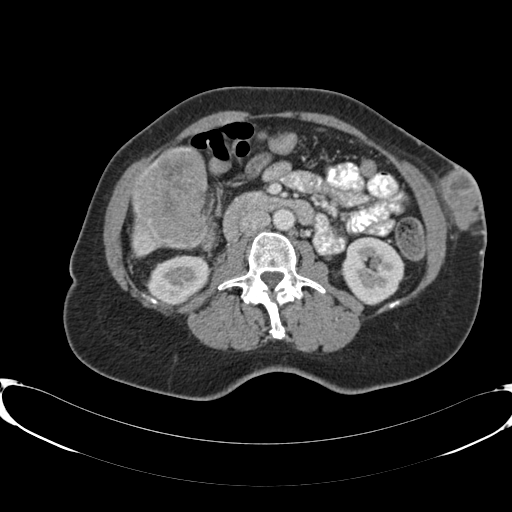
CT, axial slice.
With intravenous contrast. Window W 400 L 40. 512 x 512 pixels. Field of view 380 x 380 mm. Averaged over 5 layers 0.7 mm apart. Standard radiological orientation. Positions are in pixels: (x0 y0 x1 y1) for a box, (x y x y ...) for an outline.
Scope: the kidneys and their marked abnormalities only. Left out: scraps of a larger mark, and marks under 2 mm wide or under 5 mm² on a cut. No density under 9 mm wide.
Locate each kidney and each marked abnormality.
Right kidney (148 254 211 307), at the level of its lower pole. Left kidney (340 235 406 307).
No focal lesion is recorded in either kidney on this cut.